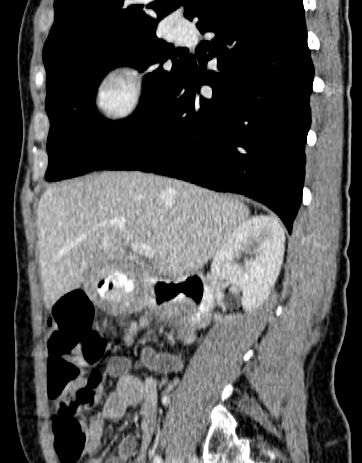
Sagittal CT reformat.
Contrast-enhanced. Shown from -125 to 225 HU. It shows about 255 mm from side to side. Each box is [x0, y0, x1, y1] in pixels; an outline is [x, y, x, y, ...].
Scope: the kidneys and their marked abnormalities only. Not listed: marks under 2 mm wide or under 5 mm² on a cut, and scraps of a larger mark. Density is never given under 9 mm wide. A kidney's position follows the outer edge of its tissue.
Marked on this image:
Right kidney tissue: [209, 213, 287, 313].
No focal abnormality is marked in the right kidney on this image.